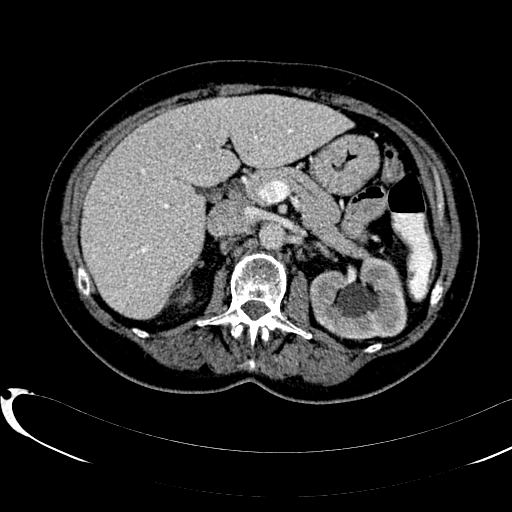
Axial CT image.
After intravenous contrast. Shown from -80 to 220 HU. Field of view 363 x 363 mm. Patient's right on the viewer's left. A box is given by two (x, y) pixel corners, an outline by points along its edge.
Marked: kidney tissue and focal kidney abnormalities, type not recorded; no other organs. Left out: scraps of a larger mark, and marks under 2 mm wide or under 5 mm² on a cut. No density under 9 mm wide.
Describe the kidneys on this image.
Right kidney tissue: in two parts, (177, 287)-(186, 305) and (186, 282)-(195, 304). Left kidney tissue: outline (373, 259) (388, 263) (393, 267) (397, 274) (403, 290) (403, 302) (406, 308) (405, 326) (399, 333) (394, 336) (376, 338) (371, 340) (347, 339) (327, 330) (319, 322) (312, 311) (310, 288) (313, 280) (316, 277) (329, 271) (337, 271) (346, 276) (349, 281) (337, 292) (336, 303) (338, 307) (348, 315) (356, 316) (362, 314) (372, 309) (376, 302) (376, 297) (373, 292) (373, 284) (373, 283) (371, 287) (362, 287) (356, 282) (356, 276) (363, 263).
No focal abnormality is recorded in either kidney on this cut.